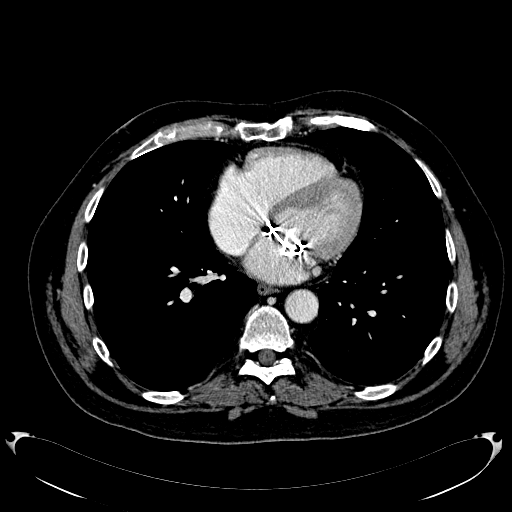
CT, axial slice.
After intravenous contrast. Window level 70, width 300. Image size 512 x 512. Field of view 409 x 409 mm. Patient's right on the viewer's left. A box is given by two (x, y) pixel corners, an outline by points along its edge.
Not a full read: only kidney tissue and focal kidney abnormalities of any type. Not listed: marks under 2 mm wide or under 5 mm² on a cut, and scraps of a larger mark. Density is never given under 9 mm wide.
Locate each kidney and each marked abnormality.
No kidney is on this slice, which lies about 7 cm above the level of the kidneys.